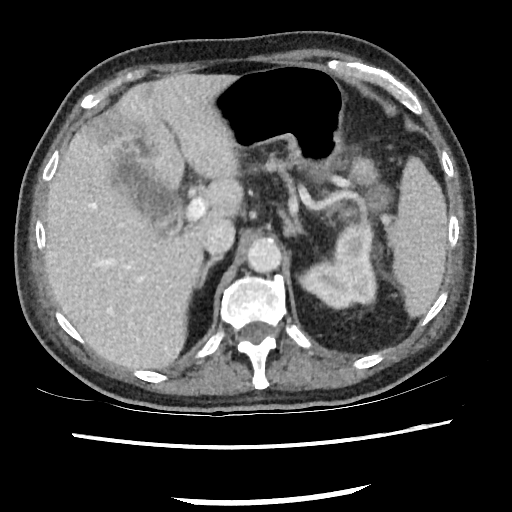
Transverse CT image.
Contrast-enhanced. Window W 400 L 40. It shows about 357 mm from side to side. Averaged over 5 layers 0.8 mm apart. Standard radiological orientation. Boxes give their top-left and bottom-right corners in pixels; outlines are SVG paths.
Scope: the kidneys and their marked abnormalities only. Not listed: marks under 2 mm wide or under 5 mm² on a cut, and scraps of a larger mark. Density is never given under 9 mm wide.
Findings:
The right kidney is not seen on this cut. Left kidney tissue: outline M353 224H359V226L362 229H370V236L373 238V250L371 251L370 255V264L371 269L374 272V276L376 277V300L374 301V303L369 305L357 303L352 304L350 307L336 310L335 308L328 307L316 295L308 293L306 290H304L303 286L300 283V275L303 274L305 271L309 270L314 265L319 264L320 262H332L334 260V252L336 251L338 235L344 229Z.
- The left kidney has a focal abnormality of 19 by 18 mm, anterior part, at x1=364 y1=185 x2=392 y2=212; on this cut it lies apart from the kidney tissue, which it reaches on other slices; average density 45 HU.